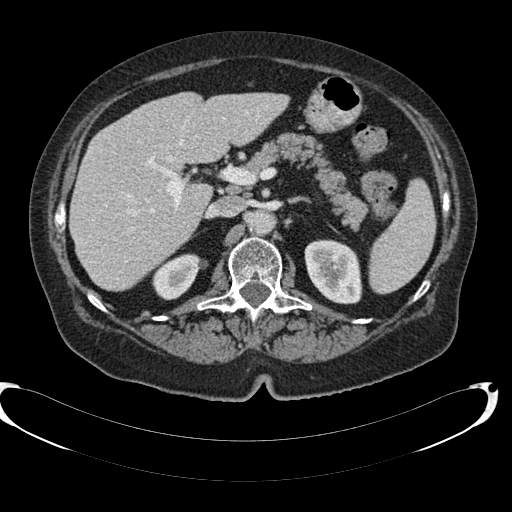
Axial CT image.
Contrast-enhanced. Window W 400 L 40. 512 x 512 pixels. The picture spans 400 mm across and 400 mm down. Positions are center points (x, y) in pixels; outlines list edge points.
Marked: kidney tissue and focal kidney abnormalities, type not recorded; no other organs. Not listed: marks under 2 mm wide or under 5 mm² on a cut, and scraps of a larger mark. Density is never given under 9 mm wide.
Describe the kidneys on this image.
Right kidney tissue: outline (183, 255) (198, 256) (199, 269) (196, 278) (193, 281) (191, 287) (186, 292) (181, 294) (177, 298) (171, 298) (170, 300) (165, 300) (156, 293) (154, 286) (152, 285) (152, 278) (154, 277) (156, 270) (158, 270) (166, 262) (176, 259) (177, 257), at the level of its upper pole. Left kidney tissue: outline (316, 241) (339, 242) (346, 244) (352, 250) (355, 251) (358, 263) (360, 264) (362, 285) (360, 301) (352, 304) (340, 304) (334, 302) (325, 297) (312, 283) (310, 276) (308, 275) (305, 251) (308, 244), cut through its upper pole.
- Focal abnormality of the right kidney, medial part, 9 x 8 mm, at center (203, 264).